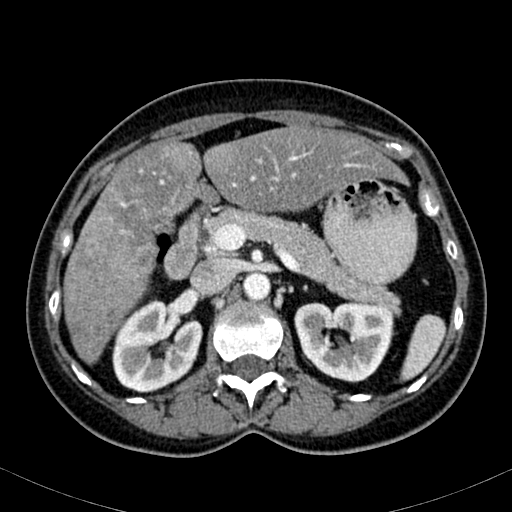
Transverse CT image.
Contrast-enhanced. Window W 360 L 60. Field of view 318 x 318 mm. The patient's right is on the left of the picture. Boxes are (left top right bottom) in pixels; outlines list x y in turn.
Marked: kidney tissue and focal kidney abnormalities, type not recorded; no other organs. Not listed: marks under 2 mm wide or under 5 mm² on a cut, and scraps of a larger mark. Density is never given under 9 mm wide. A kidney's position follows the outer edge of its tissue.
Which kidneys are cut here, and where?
Right kidney tissue: (110 300 205 394). Left kidney tissue: (293 301 394 383).
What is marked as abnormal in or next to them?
No focal abnormality is marked in either kidney on this image.